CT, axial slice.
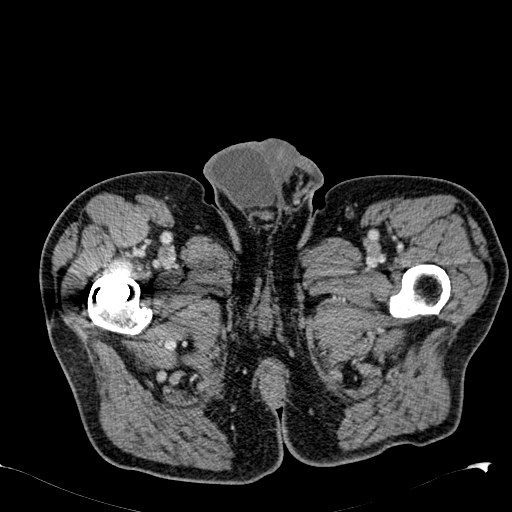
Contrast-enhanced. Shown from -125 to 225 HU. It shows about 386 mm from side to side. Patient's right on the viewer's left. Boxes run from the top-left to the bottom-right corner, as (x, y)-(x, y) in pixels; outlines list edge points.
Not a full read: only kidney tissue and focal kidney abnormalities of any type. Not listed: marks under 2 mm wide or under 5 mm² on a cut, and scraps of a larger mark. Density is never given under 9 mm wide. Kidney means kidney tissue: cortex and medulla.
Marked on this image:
No kidney is on this slice, which lies about 22 cm below the level of the kidney.